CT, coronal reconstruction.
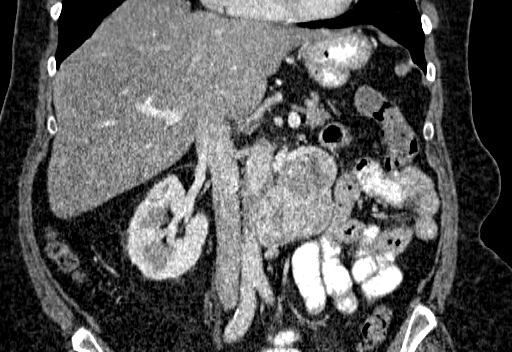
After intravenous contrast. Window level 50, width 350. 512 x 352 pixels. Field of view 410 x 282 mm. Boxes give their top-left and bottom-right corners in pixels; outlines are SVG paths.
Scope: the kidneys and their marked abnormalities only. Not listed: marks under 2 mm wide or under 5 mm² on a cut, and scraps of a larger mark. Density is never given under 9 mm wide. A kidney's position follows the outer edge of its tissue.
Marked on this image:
The right renal parenchyma is at x1=124 y1=173 x2=209 y2=281. The left renal fossa holds no kidney.
Abnormality of the right kidney, 0.6 x 0.5 cm, at x1=150 y1=196 x2=159 y2=203.